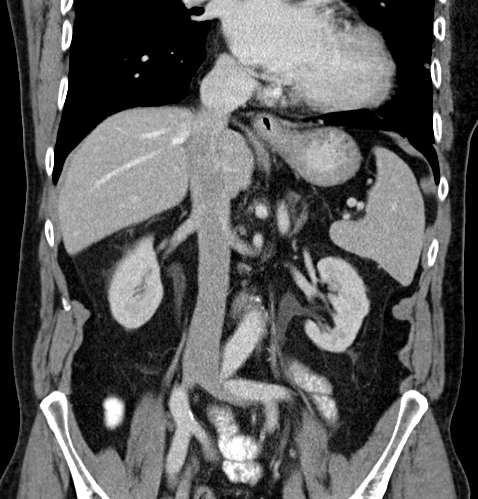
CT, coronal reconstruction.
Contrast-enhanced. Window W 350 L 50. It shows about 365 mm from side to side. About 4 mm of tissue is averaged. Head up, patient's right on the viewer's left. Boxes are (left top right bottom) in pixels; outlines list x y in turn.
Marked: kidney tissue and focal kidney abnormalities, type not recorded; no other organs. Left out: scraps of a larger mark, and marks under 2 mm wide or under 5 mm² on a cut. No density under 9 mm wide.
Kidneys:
Right kidney tissue: (107 235 165 331). The left renal parenchyma is at (303 254 371 355).
No focal abnormality is marked in either kidney on this image.